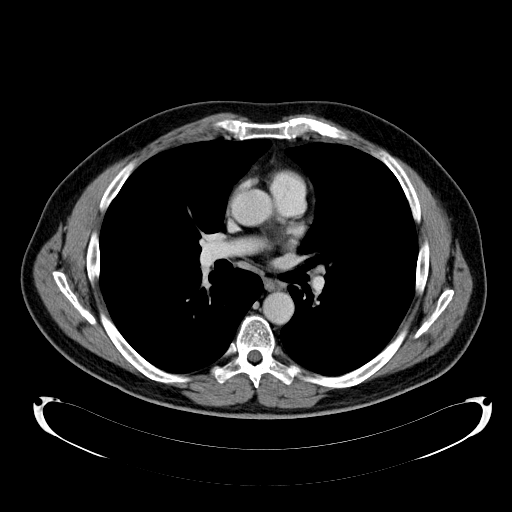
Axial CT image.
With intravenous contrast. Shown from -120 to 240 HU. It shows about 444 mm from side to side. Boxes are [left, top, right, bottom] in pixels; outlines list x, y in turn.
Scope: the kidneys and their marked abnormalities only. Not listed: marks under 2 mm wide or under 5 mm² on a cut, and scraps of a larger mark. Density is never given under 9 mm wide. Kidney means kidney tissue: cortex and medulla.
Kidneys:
The slice lies above the level of the kidneys, by roughly 16 cm; no kidney tissue is cut.